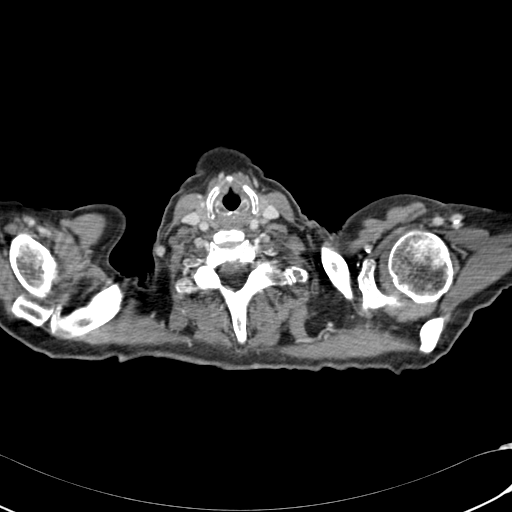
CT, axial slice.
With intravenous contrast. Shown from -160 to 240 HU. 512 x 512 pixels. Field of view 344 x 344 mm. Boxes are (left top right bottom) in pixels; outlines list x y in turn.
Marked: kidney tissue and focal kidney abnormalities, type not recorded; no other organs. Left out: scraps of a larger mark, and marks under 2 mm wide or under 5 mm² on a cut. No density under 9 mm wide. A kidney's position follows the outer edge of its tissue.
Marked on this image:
No kidney is on this slice, which lies roughly 25 cm above the level of the kidneys.